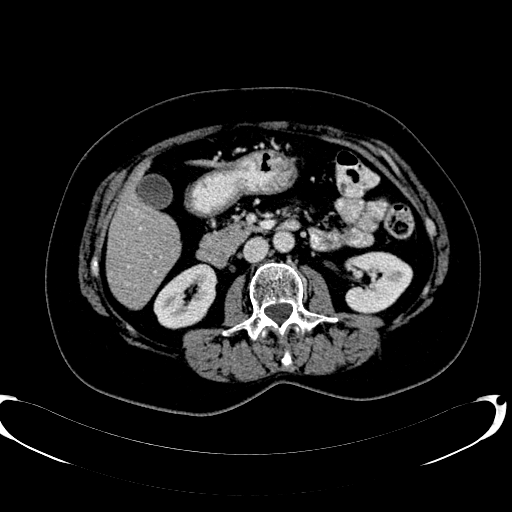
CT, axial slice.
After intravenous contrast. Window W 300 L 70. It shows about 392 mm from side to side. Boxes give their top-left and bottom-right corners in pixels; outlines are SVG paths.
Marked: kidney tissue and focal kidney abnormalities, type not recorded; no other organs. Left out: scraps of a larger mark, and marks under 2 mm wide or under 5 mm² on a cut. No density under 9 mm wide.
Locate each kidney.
The right renal parenchyma is at x1=152 y1=262 x2=219 y2=330. Left kidney tissue: x1=344 y1=250 x2=415 y2=315, cut through its middle third.
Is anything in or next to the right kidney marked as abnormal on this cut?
No. No focal abnormality is marked in the right kidney on this image.
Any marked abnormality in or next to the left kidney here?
No. No lesion is recorded in the left kidney on this cut.